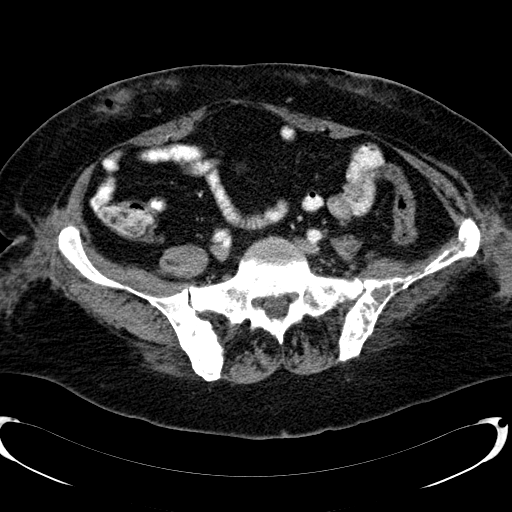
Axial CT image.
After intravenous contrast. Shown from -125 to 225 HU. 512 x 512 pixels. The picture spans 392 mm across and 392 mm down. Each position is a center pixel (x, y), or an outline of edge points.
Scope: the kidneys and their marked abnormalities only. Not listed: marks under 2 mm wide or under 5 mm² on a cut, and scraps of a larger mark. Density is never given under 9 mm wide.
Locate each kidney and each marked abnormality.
This slice is about 8 cm below the level of the kidneys and shows no kidney.